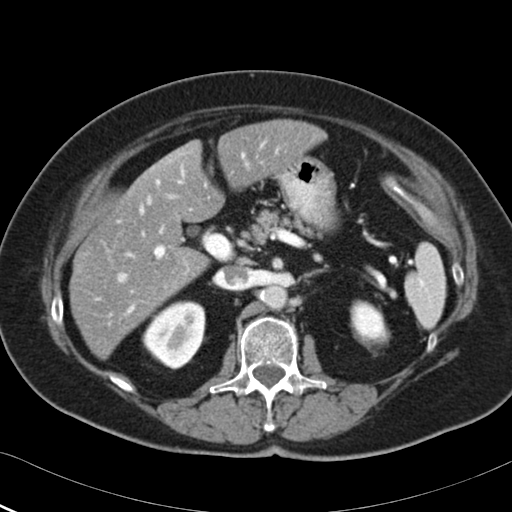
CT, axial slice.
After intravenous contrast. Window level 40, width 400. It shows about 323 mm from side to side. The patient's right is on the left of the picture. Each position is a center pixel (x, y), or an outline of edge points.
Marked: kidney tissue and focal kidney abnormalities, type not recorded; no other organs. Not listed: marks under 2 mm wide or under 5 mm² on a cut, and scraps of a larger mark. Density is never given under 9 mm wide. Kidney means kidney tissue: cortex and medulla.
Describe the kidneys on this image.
Right kidney tissue: outline (189, 302) (198, 306) (204, 312) (205, 329) (202, 341) (198, 350) (183, 365) (180, 367) (167, 367) (172, 365) (164, 363) (157, 358) (148, 347) (147, 333) (152, 323) (166, 310) (181, 303), at the level of its upper pole. Left kidney tissue: outline (360, 304) (368, 304) (374, 308) (381, 316) (383, 323) (383, 331) (380, 338) (369, 339) (363, 337) (355, 327) (354, 325) (354, 310) (356, 306), cut through its upper pole.
No focal abnormality is marked in either kidney on this image.